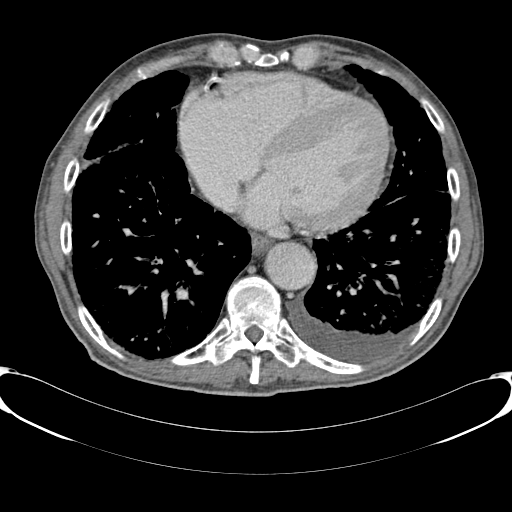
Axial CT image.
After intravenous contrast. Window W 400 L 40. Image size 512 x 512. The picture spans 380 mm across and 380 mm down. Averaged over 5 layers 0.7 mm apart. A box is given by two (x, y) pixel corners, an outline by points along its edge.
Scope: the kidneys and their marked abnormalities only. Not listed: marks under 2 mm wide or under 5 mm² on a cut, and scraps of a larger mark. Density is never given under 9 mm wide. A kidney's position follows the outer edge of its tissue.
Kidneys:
This slice is roughly 6 cm above the level of the kidneys and shows no kidney.